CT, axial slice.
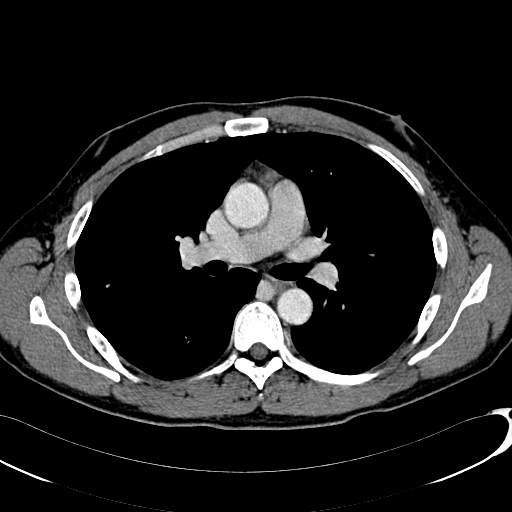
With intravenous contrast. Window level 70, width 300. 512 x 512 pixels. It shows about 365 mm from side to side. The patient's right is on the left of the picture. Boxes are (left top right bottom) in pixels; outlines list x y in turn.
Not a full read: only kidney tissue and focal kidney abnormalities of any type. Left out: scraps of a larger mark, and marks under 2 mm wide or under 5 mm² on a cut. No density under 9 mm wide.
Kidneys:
The slice lies above the level of the kidneys, by roughly 16 cm; no kidney tissue is cut.